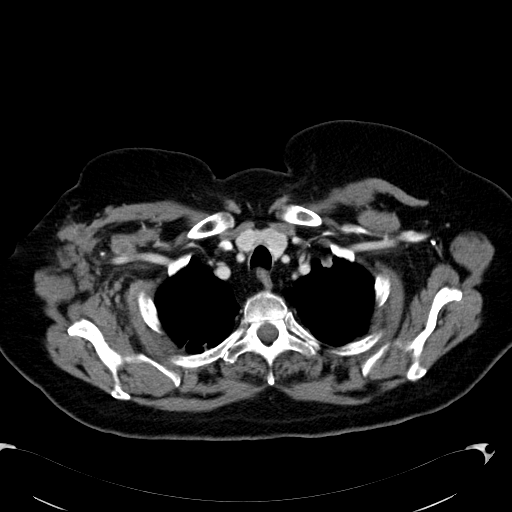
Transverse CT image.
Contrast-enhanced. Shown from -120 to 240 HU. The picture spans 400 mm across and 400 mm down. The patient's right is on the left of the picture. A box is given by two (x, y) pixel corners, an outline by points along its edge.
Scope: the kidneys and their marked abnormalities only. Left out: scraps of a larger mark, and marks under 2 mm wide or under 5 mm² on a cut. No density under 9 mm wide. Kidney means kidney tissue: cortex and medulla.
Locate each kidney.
This slice is roughly 22 cm above the level of the kidneys and shows no kidney.
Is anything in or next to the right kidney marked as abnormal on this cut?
No.
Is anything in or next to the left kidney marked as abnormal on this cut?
No.